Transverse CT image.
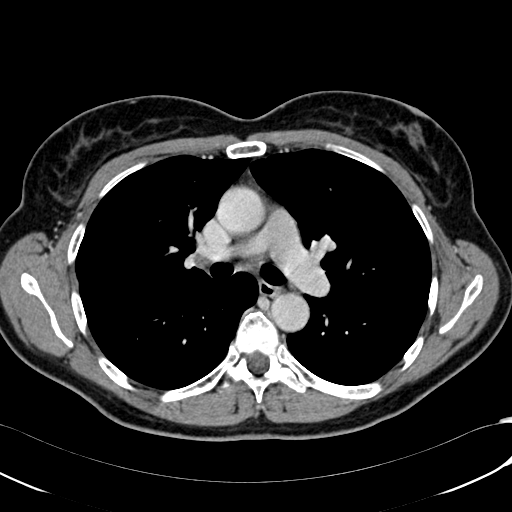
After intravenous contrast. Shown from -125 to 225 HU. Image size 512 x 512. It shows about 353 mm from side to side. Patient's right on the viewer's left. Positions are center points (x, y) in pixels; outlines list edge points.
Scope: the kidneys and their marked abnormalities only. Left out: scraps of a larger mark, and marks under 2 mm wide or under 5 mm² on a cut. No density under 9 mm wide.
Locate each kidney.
The slice lies above the level of the kidneys, by about 16 cm; no kidney tissue is cut.
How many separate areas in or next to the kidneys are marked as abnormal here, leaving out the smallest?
None.